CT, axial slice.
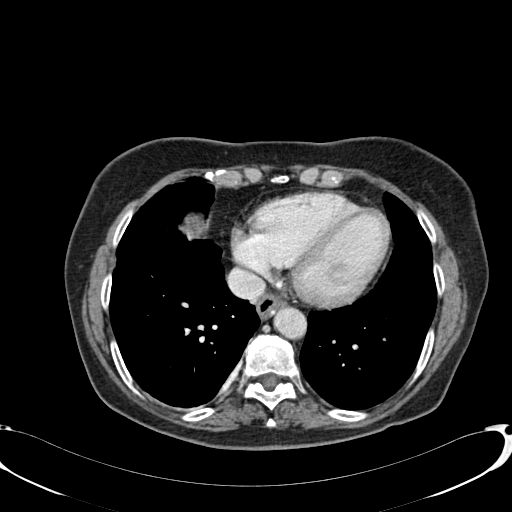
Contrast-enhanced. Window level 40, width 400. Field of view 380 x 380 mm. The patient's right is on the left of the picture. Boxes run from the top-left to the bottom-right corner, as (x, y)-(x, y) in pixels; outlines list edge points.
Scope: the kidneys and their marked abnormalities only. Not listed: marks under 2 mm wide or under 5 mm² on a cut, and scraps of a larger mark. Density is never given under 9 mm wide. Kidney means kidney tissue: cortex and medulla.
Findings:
No kidney is on this slice, which lies roughly 7 cm above the level of the kidneys.